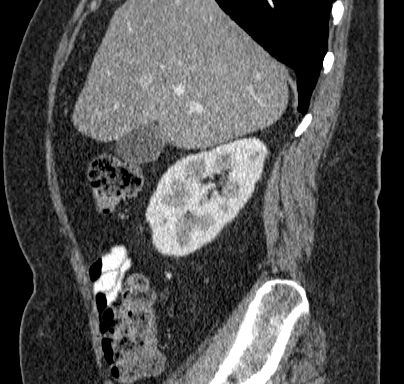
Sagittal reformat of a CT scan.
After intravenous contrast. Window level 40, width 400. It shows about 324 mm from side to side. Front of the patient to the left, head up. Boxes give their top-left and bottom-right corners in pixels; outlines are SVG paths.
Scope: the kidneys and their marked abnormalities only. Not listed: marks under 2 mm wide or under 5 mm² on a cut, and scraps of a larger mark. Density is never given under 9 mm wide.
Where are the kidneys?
Right kidney x1=144 y1=137 x2=270 y2=259.
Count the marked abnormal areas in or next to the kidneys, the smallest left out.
One.
Right renal focal lesion, at x1=183 y1=174 x2=190 y2=181; seen only at its margin on this cut.